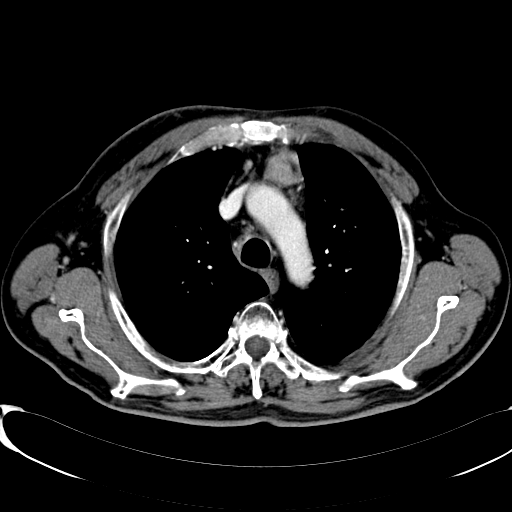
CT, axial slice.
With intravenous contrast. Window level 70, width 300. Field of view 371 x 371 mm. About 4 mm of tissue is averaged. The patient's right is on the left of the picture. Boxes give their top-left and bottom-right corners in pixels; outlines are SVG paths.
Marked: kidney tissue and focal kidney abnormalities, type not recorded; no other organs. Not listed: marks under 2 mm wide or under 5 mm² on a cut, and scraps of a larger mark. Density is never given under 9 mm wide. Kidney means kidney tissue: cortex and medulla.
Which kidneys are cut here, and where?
This slice is about 19 cm above the level of the kidneys and shows no kidney.
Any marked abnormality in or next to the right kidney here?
No.
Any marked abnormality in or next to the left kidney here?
No.